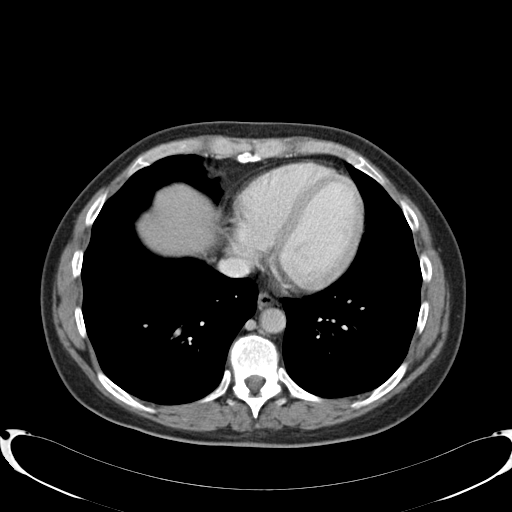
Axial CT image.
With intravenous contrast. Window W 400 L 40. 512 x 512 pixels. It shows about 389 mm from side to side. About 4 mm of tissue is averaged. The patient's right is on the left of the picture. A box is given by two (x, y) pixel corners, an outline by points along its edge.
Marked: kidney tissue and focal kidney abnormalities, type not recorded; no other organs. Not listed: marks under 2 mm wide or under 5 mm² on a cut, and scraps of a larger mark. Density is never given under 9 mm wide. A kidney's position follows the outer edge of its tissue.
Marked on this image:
The slice lies above the level of the kidneys, by about 7 cm; no kidney tissue is cut.